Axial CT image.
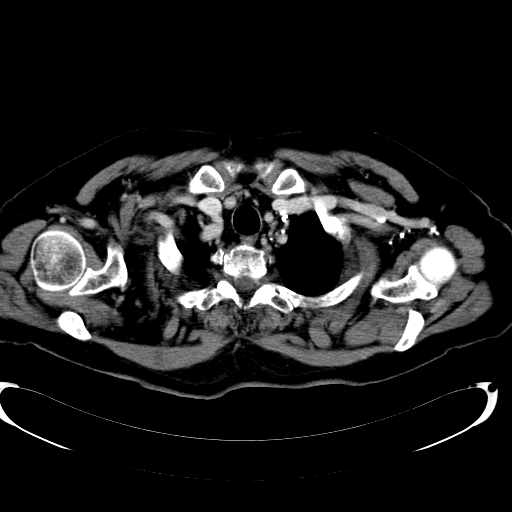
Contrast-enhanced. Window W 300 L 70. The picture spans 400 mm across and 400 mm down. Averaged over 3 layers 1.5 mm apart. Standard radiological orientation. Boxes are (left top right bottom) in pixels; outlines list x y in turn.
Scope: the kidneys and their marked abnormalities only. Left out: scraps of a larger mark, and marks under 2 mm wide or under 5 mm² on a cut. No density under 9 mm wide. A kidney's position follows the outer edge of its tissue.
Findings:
This slice is roughly 28 cm above the level of the kidneys and shows no kidney.